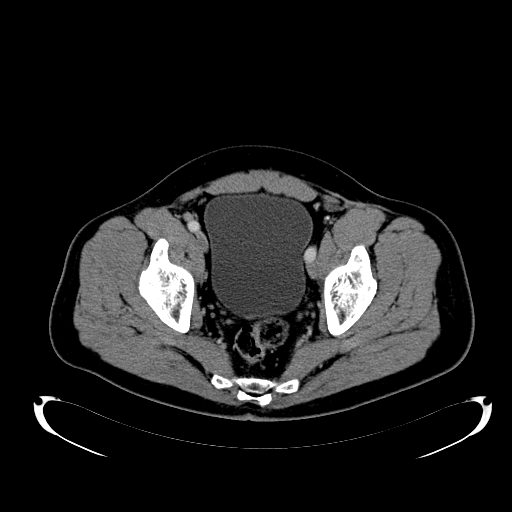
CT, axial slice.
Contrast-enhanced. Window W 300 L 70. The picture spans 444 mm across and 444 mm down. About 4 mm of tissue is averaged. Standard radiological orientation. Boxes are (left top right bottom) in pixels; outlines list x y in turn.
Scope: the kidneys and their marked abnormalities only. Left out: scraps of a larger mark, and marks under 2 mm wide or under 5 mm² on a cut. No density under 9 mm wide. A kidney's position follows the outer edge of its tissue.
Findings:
The slice lies below the level of the kidneys, by roughly 13 cm; no kidney tissue is cut.